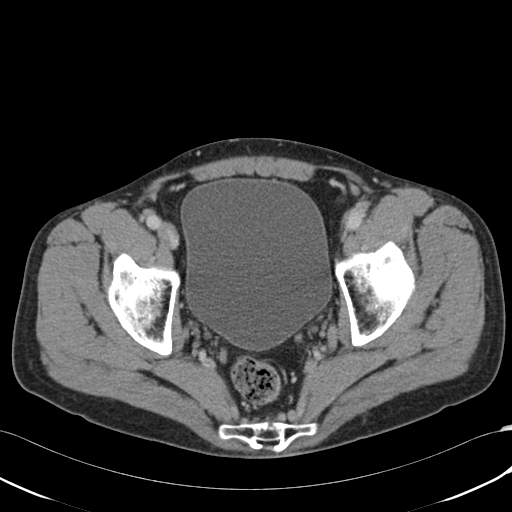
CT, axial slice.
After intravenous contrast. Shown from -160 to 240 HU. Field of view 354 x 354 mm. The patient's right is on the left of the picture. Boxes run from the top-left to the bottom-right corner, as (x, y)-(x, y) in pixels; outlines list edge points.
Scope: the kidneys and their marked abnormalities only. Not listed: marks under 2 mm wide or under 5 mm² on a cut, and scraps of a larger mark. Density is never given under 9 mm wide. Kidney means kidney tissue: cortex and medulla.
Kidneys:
The slice lies below the level of the kidneys, by roughly 14 cm; no kidney tissue is cut.